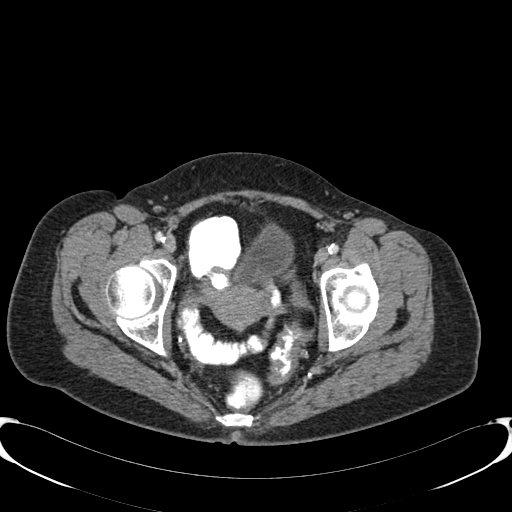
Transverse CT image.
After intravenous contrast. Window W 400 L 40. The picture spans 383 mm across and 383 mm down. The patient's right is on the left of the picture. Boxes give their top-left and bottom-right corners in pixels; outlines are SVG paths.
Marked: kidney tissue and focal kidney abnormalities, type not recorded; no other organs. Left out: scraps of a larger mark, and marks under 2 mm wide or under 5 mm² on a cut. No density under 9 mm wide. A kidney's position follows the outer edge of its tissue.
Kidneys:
The slice lies below the level of the kidneys, by roughly 14 cm; no kidney tissue is cut.